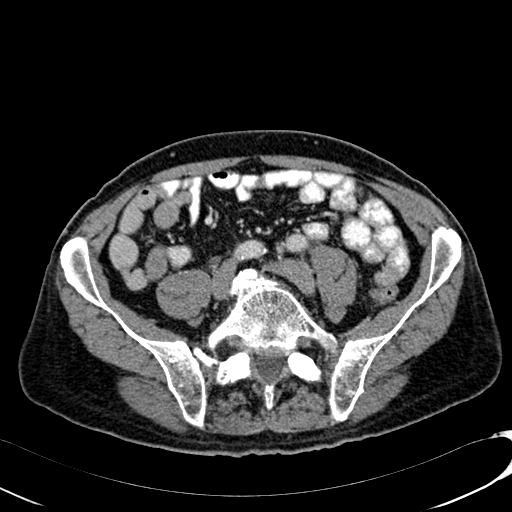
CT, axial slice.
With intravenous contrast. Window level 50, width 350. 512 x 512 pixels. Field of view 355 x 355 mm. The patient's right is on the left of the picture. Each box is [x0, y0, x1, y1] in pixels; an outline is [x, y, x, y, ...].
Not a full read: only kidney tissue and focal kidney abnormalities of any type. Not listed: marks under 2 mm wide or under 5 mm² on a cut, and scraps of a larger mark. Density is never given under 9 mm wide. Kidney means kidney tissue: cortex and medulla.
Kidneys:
The slice lies below the level of the kidneys, by roughly 5 cm; no kidney tissue is cut.